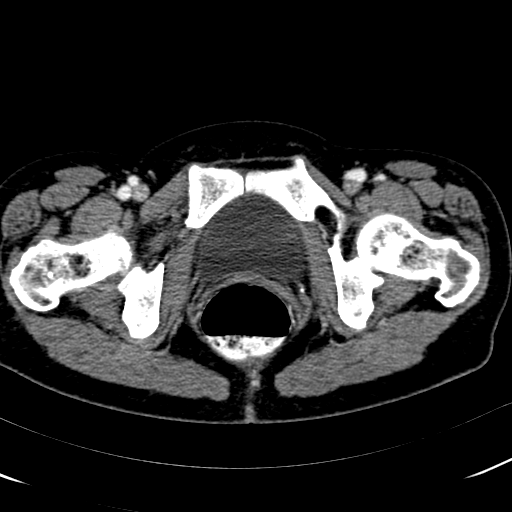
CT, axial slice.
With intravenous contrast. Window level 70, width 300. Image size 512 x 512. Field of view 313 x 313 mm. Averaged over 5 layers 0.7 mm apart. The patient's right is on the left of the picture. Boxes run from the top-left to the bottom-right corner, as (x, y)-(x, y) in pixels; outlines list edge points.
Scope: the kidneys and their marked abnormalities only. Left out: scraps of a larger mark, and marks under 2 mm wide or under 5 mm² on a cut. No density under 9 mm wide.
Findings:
This slice is roughly 19 cm below the level of the kidneys and shows no kidney.